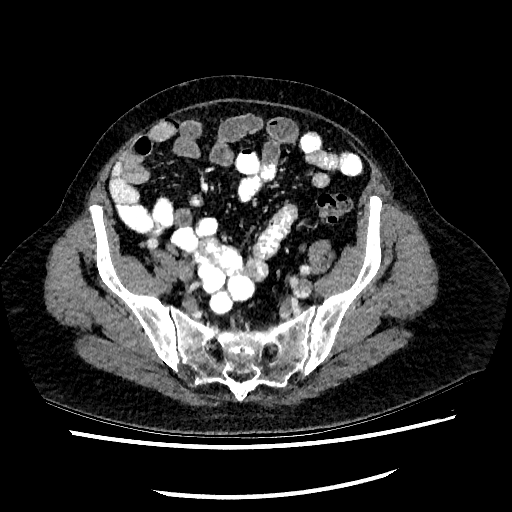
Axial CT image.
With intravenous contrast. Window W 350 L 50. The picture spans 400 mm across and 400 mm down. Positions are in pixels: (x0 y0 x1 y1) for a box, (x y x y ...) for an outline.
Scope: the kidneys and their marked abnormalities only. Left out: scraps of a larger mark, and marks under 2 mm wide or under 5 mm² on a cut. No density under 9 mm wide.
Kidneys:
This slice is roughly 6 cm below the level of the kidneys and shows no kidney.